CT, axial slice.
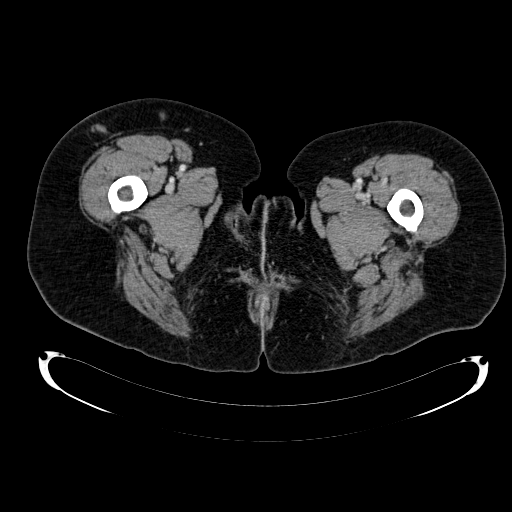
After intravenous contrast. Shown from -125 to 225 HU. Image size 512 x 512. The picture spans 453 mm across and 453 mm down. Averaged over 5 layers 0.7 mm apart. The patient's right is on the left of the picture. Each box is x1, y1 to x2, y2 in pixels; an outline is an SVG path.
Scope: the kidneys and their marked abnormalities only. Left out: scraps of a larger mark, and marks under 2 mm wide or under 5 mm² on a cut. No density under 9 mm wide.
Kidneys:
The slice lies below the level of the kidneys, by about 24 cm; no kidney tissue is cut.